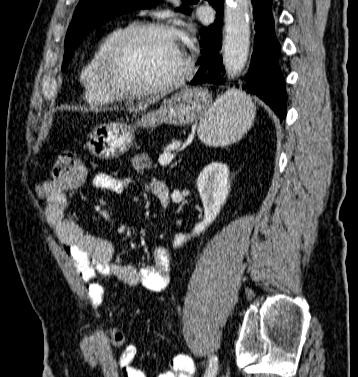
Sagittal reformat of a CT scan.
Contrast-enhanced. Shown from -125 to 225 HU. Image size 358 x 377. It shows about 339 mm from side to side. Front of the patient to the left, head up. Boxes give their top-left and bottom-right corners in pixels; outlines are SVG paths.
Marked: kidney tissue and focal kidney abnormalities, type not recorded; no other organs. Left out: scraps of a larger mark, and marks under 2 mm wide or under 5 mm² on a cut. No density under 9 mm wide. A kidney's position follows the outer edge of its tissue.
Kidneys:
Left kidney tissue: in two parts, x1=172 y1=233 x2=193 y2=247 and outline M214 161L225 163L228 166L231 179L230 192L220 213L217 215V217L210 225L199 234L195 233L194 228L196 224L204 217V205L200 193L197 189L196 180L205 166Z.
No focal abnormality is recorded in the left kidney on this cut.